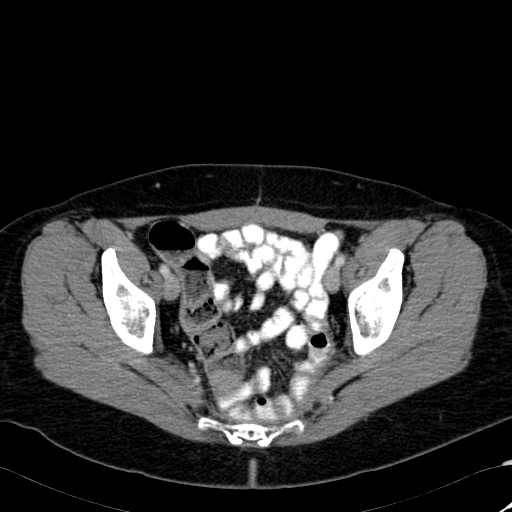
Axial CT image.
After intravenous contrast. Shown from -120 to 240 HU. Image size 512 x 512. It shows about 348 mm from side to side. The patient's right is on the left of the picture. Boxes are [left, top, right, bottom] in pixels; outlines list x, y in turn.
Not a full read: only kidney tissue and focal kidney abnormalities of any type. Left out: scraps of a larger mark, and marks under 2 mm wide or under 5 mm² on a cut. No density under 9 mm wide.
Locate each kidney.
The slice lies below the level of the kidneys, by about 10 cm; no kidney tissue is cut.
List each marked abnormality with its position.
None.